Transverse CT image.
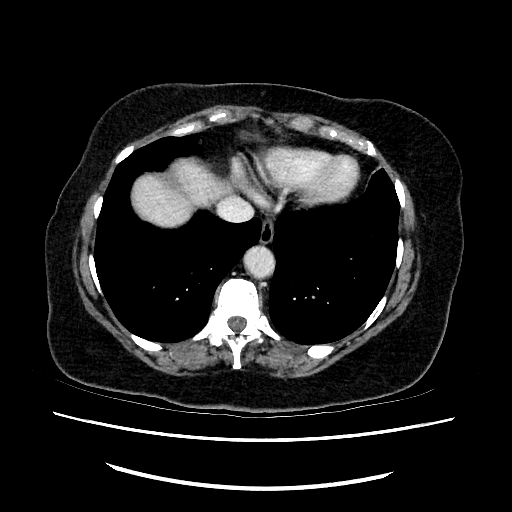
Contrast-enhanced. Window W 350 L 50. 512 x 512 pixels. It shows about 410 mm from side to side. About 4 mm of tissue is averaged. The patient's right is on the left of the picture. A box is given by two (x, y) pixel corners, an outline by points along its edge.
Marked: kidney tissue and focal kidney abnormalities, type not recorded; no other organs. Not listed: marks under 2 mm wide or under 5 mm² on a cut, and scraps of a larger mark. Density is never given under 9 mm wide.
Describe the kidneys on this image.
The slice lies above the level of the kidneys, by roughly 5 cm; no kidney tissue is cut.